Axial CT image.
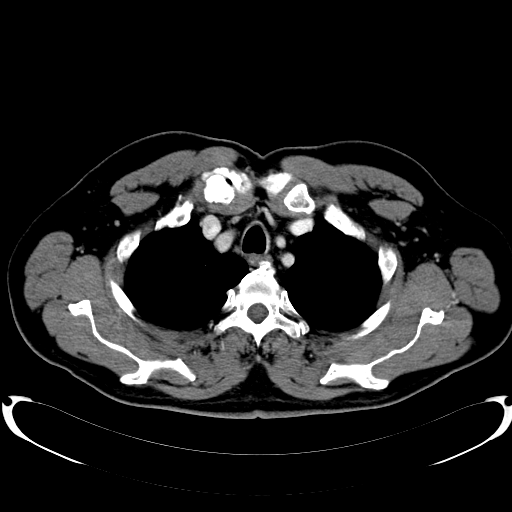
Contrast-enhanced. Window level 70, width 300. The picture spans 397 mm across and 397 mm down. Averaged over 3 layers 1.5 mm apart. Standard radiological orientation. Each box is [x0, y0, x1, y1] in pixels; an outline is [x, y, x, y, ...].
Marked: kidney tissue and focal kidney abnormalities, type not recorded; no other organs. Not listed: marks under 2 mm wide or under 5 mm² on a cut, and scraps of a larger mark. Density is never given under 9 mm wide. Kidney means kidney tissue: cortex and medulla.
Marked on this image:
The slice lies above the level of the kidneys, by roughly 24 cm; no kidney tissue is cut.